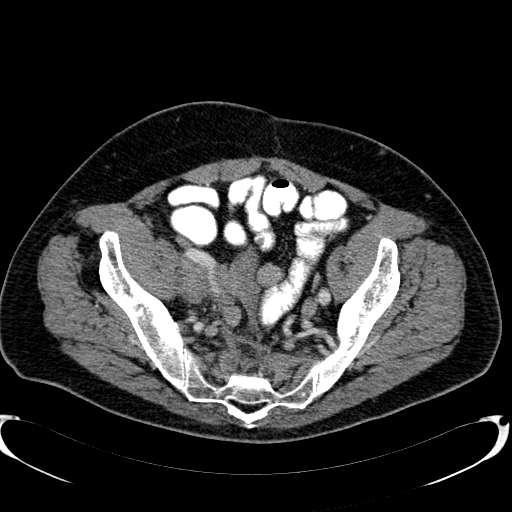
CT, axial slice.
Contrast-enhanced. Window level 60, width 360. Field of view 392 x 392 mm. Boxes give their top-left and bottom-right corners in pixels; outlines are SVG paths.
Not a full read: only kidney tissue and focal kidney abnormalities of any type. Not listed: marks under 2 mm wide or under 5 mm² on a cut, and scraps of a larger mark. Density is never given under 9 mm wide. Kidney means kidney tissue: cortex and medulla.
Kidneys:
The slice lies below the level of the kidneys, by roughly 9 cm; no kidney tissue is cut.